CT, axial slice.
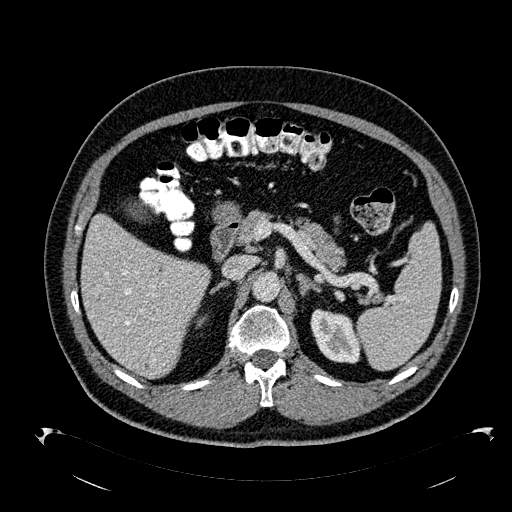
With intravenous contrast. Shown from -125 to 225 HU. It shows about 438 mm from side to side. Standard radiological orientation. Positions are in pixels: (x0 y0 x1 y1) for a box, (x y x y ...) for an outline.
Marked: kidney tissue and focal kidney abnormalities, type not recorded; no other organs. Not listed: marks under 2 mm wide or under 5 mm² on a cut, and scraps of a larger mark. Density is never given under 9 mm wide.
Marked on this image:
Right kidney (194 312 211 329). Left kidney tissue: outline (315 312 325 312 337 316 342 316 352 322 361 349 361 358 358 362 336 362 322 353 318 346 318 342 313 330 311 329 311 318), at the level of its upper pole.
No focal abnormality is marked in either kidney on this image.